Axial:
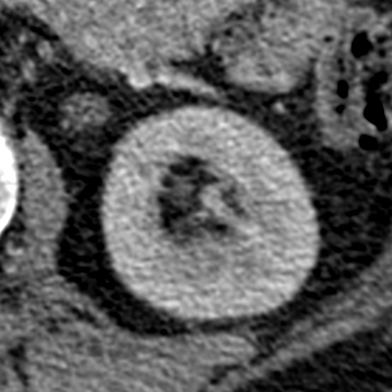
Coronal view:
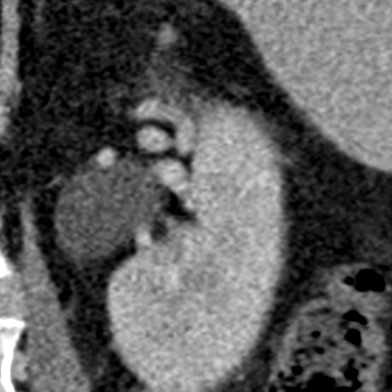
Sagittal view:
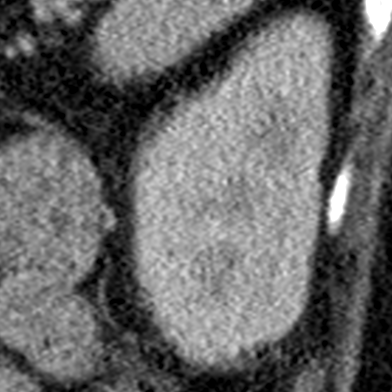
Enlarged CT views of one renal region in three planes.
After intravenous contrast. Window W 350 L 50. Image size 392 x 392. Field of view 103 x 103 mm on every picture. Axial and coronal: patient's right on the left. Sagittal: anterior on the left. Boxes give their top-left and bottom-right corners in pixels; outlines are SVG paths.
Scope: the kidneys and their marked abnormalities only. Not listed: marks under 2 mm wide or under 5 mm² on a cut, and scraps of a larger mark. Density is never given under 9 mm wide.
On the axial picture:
Left kidney tissue: x1=99 y1=102 x2=321 y2=324.
No abnormality is recorded in the left kidney on this cut.
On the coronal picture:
The left renal parenchyma is at x1=107 y1=105 x2=291 y2=391.
The left kidney shows no marked abnormality here.
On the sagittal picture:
Left kidney x1=127 y1=15 x2=332 y2=376.
The left kidney shows no marked abnormality here.